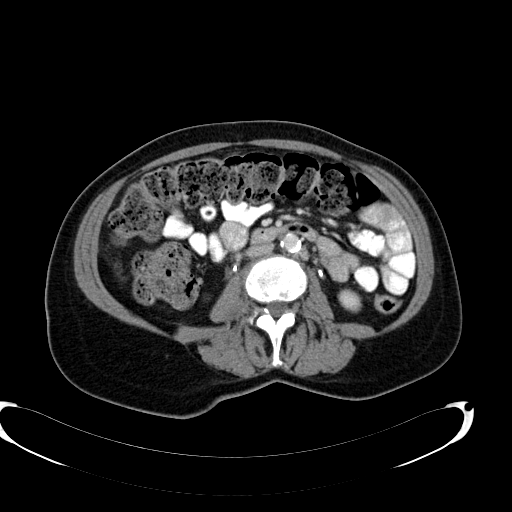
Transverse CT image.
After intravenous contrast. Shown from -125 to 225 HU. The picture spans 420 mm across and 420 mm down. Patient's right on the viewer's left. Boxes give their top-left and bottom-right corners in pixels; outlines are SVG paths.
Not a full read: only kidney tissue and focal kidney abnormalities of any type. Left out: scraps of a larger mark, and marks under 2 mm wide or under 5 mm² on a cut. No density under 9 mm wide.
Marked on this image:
This cut lies at the very end of the right kidney. The left renal parenchyma is at x1=337 y1=287 x2=364 y2=314, at the level of its lower third.
No focal abnormality is marked in the left kidney on this image.